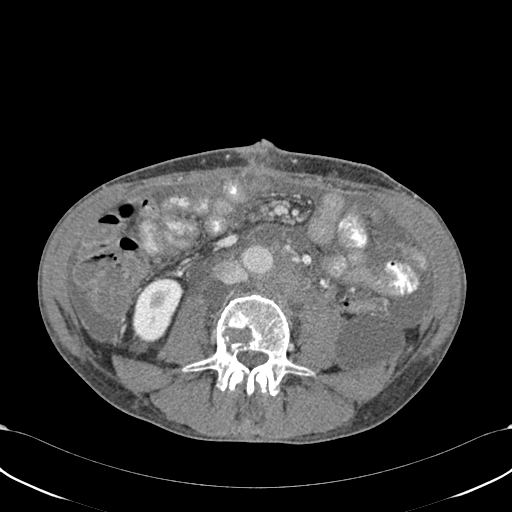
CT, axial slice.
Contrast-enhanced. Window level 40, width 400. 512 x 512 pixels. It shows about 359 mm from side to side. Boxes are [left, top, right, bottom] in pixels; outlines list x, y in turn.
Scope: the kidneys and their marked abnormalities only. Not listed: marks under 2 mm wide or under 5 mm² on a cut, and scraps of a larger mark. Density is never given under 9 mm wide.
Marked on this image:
Right kidney tissue: outline [160, 280, 177, 281, 183, 288, 183, 295, 181, 296, 177, 308, 174, 310, 173, 315, 171, 316, 170, 324, 168, 325, 164, 334, 161, 336, 161, 338, 156, 339, 153, 342, 147, 342, 144, 341, 143, 338, 138, 334, 137, 325, 135, 324, 135, 309, 137, 308, 138, 298, 143, 293, 145, 288, 148, 285, 152, 284, 153, 282]; the slice crosses its lower pole. The left kidney is not seen on this cut.
No focal lesion is recorded in the right kidney on this cut.